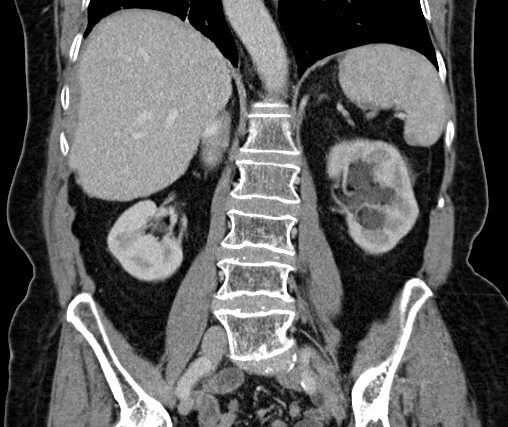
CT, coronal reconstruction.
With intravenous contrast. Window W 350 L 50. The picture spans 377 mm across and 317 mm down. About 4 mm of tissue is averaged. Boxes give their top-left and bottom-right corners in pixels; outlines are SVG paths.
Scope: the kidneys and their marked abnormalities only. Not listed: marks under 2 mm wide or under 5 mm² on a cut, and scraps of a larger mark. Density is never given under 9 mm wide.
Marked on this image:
Right kidney tissue: x1=106 y1=198 x2=185 y2=282. Left kidney tissue: x1=327 y1=139 x2=421 y2=255.
No focal lesion is recorded in either kidney on this cut.